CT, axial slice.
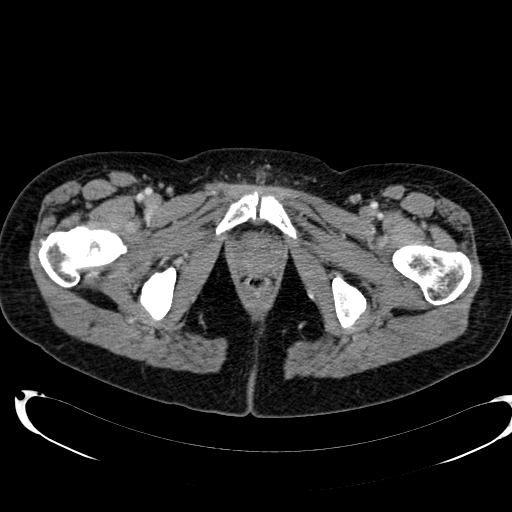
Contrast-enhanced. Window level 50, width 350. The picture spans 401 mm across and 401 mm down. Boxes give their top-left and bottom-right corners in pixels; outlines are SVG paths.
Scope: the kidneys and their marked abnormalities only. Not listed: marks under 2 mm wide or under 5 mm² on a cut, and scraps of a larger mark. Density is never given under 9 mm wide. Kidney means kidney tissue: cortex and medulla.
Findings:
The slice lies below the level of the kidneys, by about 17 cm; no kidney tissue is cut.